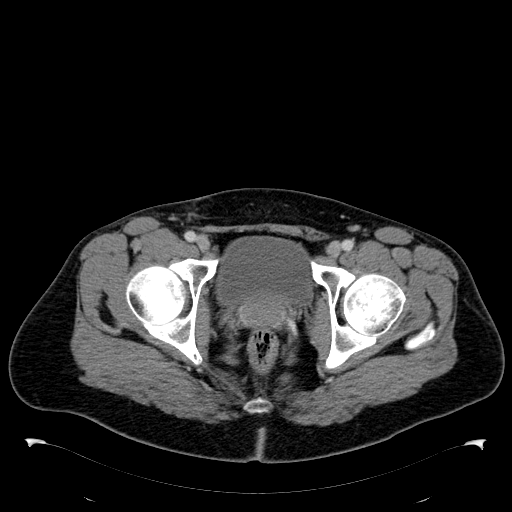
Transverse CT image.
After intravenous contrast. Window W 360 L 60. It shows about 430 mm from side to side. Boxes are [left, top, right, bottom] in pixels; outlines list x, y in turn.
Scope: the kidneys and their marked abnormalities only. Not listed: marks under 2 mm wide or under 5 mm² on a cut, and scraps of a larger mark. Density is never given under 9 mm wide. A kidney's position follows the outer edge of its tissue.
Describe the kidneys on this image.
No kidney is on this slice, which lies about 21 cm below the level of the kidneys.